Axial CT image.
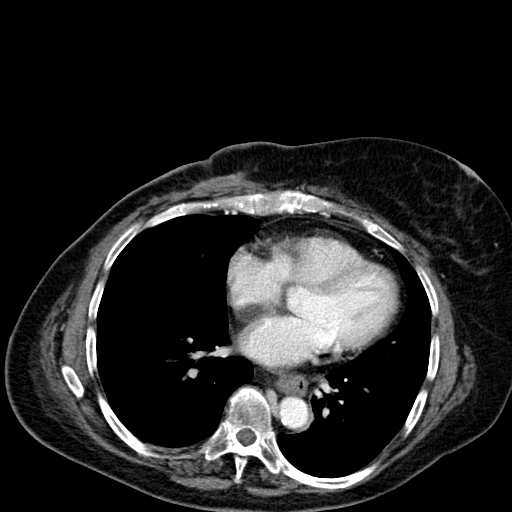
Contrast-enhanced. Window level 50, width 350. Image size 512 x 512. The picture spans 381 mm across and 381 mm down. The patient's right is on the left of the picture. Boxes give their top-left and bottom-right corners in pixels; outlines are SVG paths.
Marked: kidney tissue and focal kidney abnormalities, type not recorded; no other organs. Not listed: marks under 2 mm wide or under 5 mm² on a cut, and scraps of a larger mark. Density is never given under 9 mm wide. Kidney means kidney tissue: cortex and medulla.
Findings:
The slice lies above the level of the kidneys, by roughly 8 cm; no kidney tissue is cut.